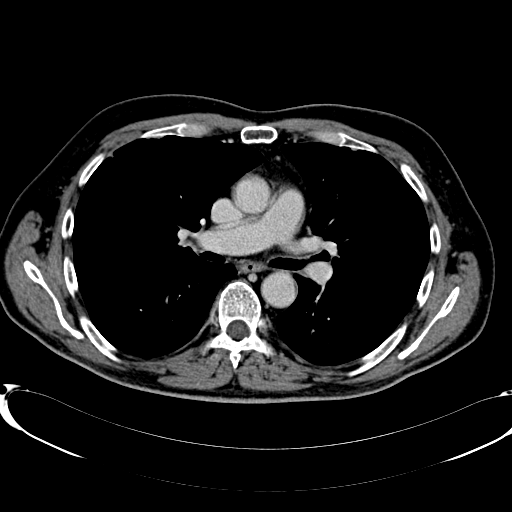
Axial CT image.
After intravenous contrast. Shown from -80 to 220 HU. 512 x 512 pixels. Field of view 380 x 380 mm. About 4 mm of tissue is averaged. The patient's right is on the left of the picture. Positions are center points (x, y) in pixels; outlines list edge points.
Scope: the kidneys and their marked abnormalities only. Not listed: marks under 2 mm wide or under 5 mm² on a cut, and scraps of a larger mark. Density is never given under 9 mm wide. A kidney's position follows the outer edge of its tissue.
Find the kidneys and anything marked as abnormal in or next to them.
This slice is about 20 cm above the level of the kidney and shows no kidney.